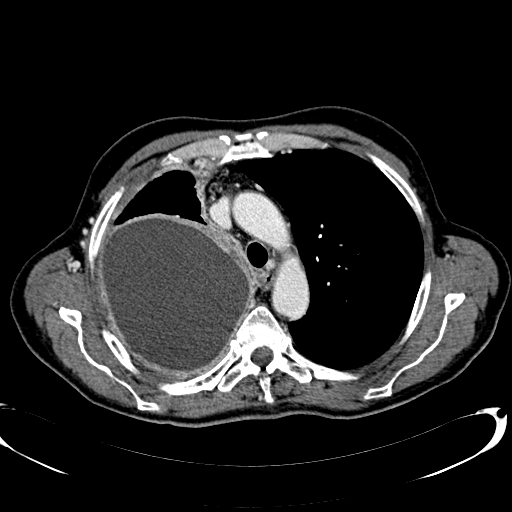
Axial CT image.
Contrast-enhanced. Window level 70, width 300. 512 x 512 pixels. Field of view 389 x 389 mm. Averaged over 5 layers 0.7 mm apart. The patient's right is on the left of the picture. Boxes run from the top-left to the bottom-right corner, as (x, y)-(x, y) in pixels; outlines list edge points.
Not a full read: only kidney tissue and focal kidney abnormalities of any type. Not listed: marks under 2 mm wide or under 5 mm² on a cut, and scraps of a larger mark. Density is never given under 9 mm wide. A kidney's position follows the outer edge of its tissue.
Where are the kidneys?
No kidney is on this slice, which lies about 20 cm above the level of the kidney.
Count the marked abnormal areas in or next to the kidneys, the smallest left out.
None.